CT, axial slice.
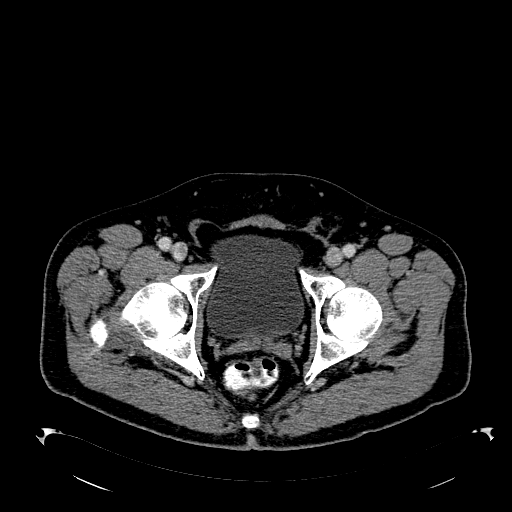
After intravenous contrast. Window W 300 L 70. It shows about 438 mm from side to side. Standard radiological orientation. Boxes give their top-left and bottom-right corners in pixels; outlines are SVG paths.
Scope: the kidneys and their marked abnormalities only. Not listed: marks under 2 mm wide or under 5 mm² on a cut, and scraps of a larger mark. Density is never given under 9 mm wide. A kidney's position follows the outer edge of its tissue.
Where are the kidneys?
This slice is roughly 16 cm below the level of the kidneys and shows no kidney.
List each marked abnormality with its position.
None.